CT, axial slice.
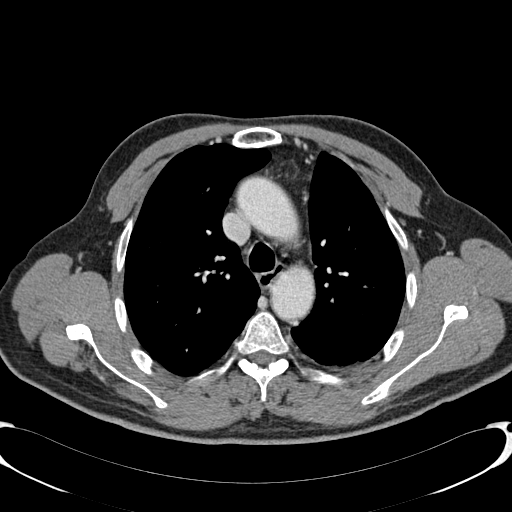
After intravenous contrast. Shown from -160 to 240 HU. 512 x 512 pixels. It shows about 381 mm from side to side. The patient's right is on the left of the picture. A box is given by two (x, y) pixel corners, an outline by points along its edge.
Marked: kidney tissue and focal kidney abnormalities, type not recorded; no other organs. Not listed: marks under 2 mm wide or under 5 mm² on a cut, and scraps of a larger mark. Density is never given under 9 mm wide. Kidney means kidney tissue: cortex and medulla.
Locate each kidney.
This slice is roughly 20 cm above the level of the kidneys and shows no kidney.
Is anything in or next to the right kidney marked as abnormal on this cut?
No.
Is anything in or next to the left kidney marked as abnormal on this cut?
No.